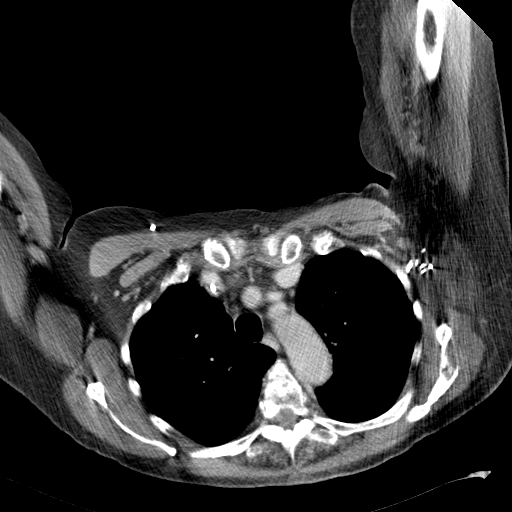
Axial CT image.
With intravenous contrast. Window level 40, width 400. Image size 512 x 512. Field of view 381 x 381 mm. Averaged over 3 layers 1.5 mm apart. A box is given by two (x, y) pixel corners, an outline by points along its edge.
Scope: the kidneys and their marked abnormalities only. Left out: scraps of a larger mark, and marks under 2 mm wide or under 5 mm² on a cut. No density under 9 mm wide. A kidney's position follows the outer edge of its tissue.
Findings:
This slice is roughly 16 cm above the level of the kidneys and shows no kidney.